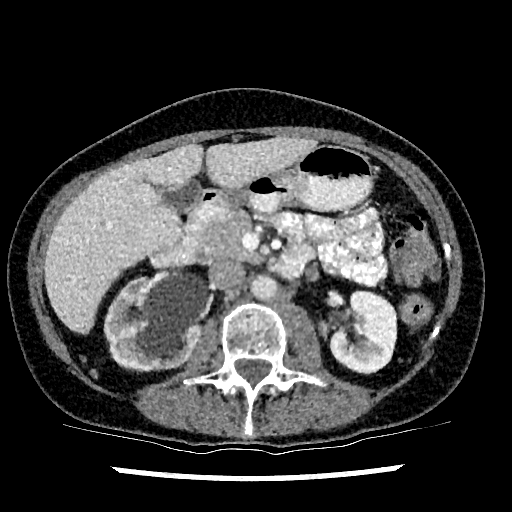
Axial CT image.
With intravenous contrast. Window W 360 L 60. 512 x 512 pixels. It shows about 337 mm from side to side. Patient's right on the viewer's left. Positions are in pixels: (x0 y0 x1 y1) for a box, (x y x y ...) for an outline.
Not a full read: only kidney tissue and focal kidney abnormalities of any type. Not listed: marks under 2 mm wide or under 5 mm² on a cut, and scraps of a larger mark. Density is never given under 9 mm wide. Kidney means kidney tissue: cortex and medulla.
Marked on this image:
Right kidney tissue: (103 276 203 374), at the level of its mid portion. Left kidney tissue: in two parts, (317 317 332 338) and outline (360 290 363 292 374 293 375 295 381 296 382 298 386 299 392 305 393 309 397 313 397 342 395 343 395 348 393 349 392 359 383 369 375 372 374 374 360 374 359 372 352 371 351 369 346 368 334 357 333 352 331 351 331 342 333 341 336 333 338 333 339 331 342 331 355 345 358 345 365 339 365 338 363 337 363 327 365 326 366 320 362 318 359 314 354 313 354 311 351 308 352 293 359 292); the slice crosses its mid portion.
No focal abnormality is marked in either kidney on this image.